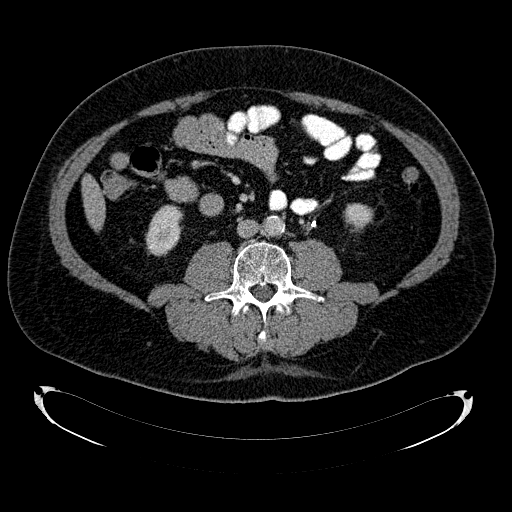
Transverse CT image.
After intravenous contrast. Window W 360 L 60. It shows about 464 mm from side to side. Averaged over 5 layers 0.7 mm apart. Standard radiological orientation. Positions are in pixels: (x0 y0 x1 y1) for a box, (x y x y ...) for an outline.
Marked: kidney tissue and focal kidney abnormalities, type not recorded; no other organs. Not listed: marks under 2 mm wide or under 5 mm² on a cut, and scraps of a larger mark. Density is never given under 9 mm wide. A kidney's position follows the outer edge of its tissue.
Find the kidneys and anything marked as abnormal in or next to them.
Right kidney tissue: outline (163 206 175 207 182 213 182 218 179 220 181 225 180 237 178 242 169 253 165 255 157 255 152 253 148 248 146 233 154 215 158 209), at the level of its lower pole. Left kidney tissue: outline (352 203 359 203 361 205 366 206 371 209 372 211 371 221 362 228 355 226 350 222 346 216 346 207).
No focal lesion is recorded in either kidney on this cut.